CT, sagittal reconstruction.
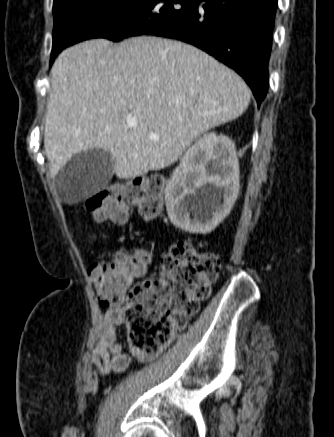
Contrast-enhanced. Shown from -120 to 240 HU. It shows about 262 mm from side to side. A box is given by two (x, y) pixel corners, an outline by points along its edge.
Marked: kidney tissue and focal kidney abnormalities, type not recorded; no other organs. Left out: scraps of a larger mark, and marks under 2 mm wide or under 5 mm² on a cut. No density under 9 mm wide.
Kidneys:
Right kidney tissue: (162, 130)-(242, 236).
No focal abnormality is marked in the right kidney on this image.